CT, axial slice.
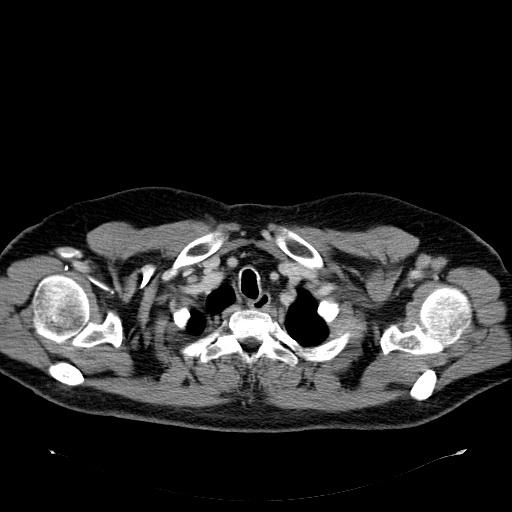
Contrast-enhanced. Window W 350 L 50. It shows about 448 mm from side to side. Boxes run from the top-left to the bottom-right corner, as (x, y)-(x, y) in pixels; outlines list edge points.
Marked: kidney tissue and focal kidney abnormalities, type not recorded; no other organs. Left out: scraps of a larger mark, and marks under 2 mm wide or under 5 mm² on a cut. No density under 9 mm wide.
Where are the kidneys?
No kidney is on this slice, which lies roughly 28 cm above the level of the kidneys.
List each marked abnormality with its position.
None.